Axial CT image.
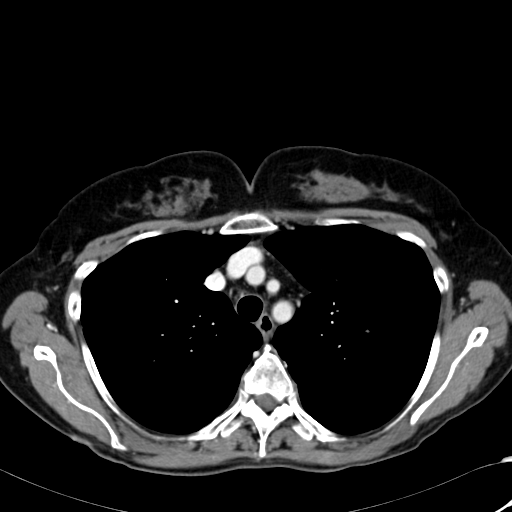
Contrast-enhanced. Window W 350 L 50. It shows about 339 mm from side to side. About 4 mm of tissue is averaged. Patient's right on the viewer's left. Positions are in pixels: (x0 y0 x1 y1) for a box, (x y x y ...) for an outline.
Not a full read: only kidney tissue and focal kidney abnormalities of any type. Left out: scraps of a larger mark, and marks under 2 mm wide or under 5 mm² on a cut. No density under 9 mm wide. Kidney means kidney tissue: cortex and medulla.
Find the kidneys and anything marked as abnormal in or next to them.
No kidney is on this slice, which lies about 20 cm above the level of the kidney.